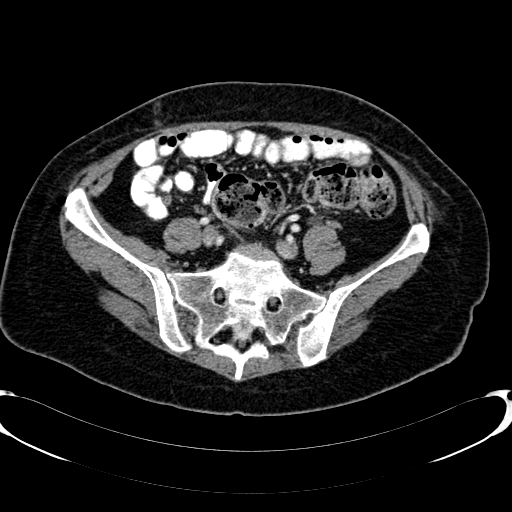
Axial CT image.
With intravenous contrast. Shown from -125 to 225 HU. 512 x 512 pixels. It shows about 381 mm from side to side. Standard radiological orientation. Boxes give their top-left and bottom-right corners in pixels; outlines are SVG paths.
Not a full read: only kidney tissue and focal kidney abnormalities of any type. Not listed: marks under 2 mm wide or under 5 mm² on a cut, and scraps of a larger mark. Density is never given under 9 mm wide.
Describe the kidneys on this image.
The slice lies below the level of the kidneys, by roughly 6 cm; no kidney tissue is cut.